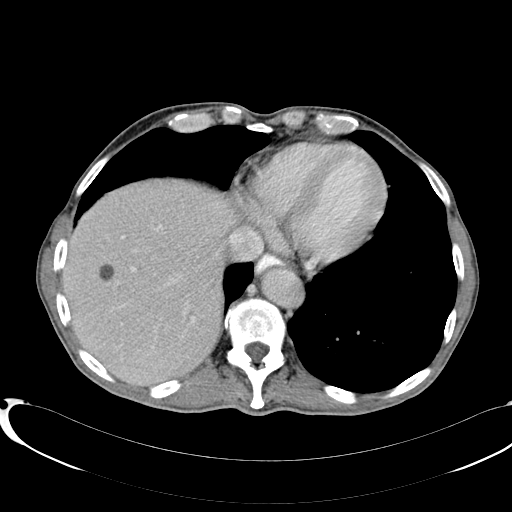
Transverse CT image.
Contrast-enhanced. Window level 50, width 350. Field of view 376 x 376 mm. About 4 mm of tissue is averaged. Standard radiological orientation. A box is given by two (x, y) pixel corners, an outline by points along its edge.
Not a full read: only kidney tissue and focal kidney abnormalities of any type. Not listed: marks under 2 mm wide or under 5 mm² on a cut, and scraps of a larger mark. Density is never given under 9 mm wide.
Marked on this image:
No kidney is on this slice, which lies roughly 3 cm above the level of the kidneys.